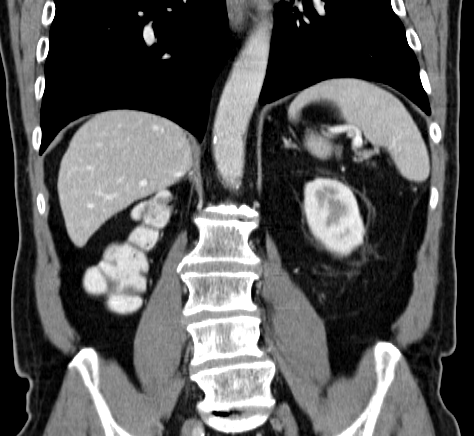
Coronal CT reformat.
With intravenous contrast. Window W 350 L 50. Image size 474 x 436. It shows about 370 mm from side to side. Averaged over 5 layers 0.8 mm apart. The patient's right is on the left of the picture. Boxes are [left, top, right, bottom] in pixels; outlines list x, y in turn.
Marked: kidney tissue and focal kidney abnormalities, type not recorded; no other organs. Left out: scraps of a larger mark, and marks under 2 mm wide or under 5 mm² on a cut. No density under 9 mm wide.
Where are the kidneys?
No right kidney on this image. Left kidney tissue: [302, 177, 367, 256].
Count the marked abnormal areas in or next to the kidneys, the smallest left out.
None.
No focal abnormality is marked in the left kidney on this image.